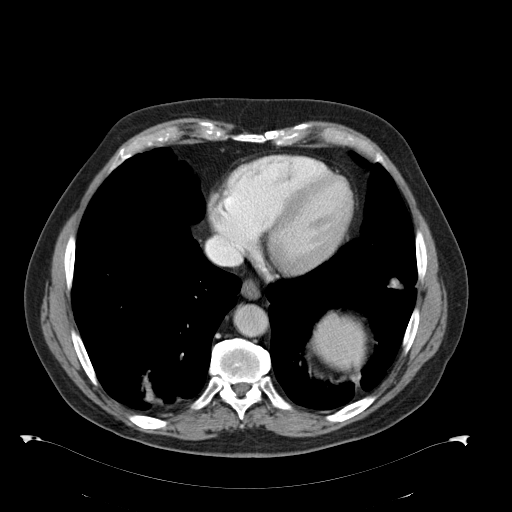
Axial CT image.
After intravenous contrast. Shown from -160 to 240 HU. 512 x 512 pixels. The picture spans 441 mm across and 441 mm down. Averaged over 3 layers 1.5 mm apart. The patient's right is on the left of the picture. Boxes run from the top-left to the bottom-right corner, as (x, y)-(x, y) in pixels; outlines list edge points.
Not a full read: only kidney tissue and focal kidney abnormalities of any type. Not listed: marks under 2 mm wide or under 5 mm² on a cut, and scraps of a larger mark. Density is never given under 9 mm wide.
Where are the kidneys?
This slice is about 5 cm above the level of the kidneys and shows no kidney.
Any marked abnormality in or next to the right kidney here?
No.
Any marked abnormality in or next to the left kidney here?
No.